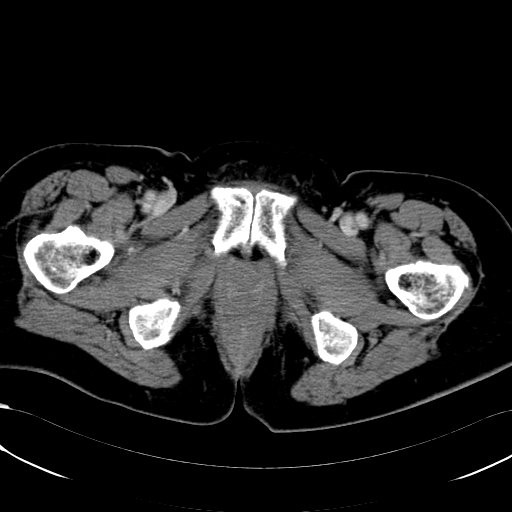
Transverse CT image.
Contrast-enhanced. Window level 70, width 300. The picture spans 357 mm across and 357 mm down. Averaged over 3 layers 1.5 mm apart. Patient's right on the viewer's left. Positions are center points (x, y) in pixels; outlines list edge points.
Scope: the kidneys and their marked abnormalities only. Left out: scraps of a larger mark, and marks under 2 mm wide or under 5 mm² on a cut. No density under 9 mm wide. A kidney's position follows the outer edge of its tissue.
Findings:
No kidney is on this slice, which lies about 16 cm below the level of the kidneys.